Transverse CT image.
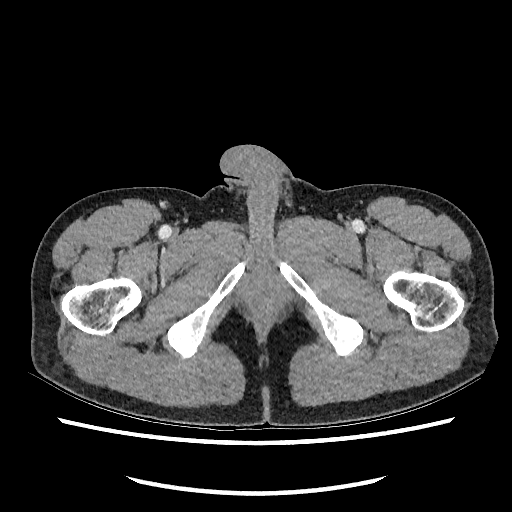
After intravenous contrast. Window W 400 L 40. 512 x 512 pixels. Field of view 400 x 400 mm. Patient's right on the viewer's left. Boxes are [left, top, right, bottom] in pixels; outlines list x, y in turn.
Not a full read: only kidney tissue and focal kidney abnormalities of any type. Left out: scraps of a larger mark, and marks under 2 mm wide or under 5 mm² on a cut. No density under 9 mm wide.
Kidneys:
This slice is about 23 cm below the level of the kidneys and shows no kidney.